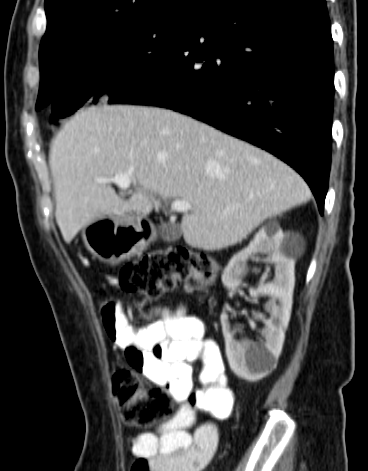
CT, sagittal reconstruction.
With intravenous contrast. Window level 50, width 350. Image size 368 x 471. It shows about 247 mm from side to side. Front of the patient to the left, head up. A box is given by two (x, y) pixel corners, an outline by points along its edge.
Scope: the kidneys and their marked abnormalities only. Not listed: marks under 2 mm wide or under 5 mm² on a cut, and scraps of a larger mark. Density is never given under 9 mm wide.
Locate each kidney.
Right kidney tissue: in two parts, outline (223, 312) (226, 312) (228, 315) (229, 329) (235, 339) (237, 341) (250, 340) (253, 342) (253, 345) (245, 354) (247, 357) (248, 369) (252, 373) (265, 373) (266, 374) (263, 379) (257, 382) (248, 382) (243, 379) (229, 365) (226, 352) (225, 338) (221, 326) (221, 315) and outline (280, 227) (283, 228) (285, 233) (281, 247) (281, 251) (289, 258) (297, 260) (295, 265) (295, 288) (293, 291) (291, 315) (289, 325) (284, 334) (283, 350) (277, 364) (274, 362) (273, 356) (265, 346) (264, 341) (267, 302) (265, 296) (262, 293) (266, 291) (267, 286) (272, 278) (274, 265) (265, 256) (256, 256) (250, 258) (243, 267) (241, 281) (233, 288) (227, 288) (224, 285) (223, 275) (224, 269) (234, 253) (241, 250) (255, 236) (258, 231) (263, 228) (267, 235) (270, 238) (271, 238).
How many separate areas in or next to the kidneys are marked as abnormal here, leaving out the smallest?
Four.
- The right kidney has an abnormality of 22 x 21 mm, lower pole, at (244, 340)-(276, 374); mean about 20 HU, darker than the nearby kidney tissue (about 100 HU).
- Abnormality of the right kidney, upper pole, 13 x 10 mm, at (263, 218)-(281, 239); average density 20 HU, close to water in density, hypodense to the adjacent parenchyma (105 HU).
- 6 x 5 mm abnormality of the right kidney, at (272, 316)-(281, 327).
- The right kidney has an abnormality of 21 x 17 mm, posterior upper pole, at (279, 229)-(307, 260); attenuation near 10 HU, near water density.